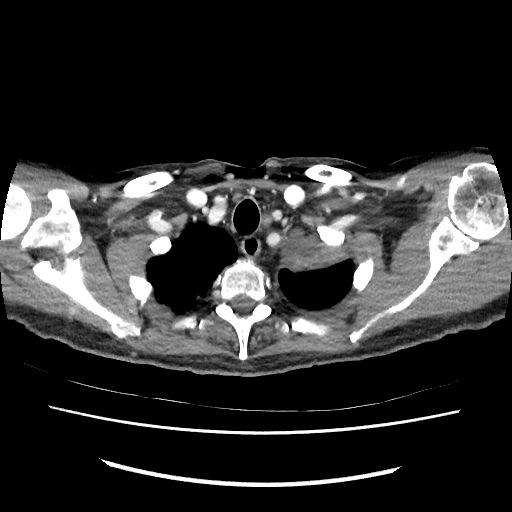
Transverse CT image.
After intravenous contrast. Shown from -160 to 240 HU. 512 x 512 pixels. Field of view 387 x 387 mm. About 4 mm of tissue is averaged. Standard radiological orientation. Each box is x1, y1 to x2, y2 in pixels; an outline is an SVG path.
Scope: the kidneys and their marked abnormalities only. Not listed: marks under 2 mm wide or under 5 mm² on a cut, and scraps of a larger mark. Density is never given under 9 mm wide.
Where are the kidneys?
No kidney is on this slice, which lies roughly 26 cm above the level of the kidney.
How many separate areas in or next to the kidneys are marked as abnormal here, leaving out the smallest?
None.